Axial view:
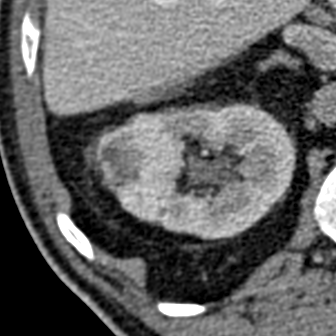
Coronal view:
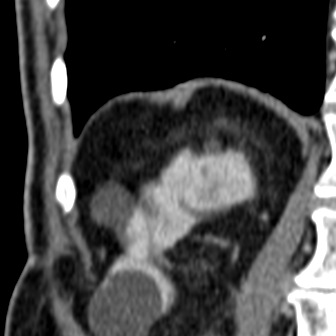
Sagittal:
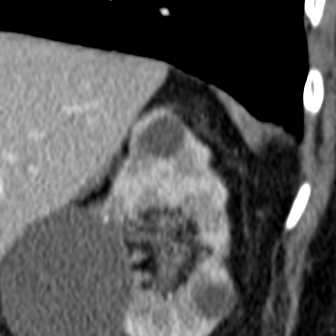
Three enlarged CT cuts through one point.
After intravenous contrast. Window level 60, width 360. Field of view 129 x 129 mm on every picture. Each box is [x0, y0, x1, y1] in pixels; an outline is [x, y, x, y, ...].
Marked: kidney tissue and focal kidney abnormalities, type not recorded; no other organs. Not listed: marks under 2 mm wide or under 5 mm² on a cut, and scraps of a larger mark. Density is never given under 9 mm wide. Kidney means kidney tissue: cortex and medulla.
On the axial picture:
Right kidney tissue: [90, 102, 299, 241].
Focal abnormality of the right kidney, lateral part, 21 x 17 mm, at [100, 130, 146, 188]; average density 50 HU, lower than the kidney tissue beside it (about 120 HU).
Focal abnormality of the right kidney, at [104, 218, 121, 233]; only its edge is cut here.
Focal abnormality of the right kidney, at [151, 218, 166, 228]; smaller than 5 mm in this plane.
Right renal focal abnormality, at [156, 204, 168, 217]; smaller than 5 mm in this plane.
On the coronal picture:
Right kidney tissue: outline [231, 148, 236, 148, 239, 151, 252, 174, 253, 198, 242, 204, 234, 204, 221, 210, 209, 212, 198, 220, 196, 225, 180, 238, 175, 246, 175, 249, 162, 253, 162, 259, 168, 264, 165, 268, 165, 273, 169, 290, 172, 295, 172, 301, 166, 310, 161, 312, 163, 299, 158, 288, 149, 275, 139, 270, 119, 270, 115, 273, 109, 273, 112, 264, 128, 248, 124, 242, 129, 230, 128, 221, 133, 211, 139, 204, 139, 201, 145, 199, 149, 195, 150, 190, 148, 186, 160, 182, 156, 180, 156, 174, 169, 162, 172, 157, 184, 156, 188, 159, 191, 157, 210, 157, 225, 149].
- Right renal focal abnormality, at [86, 268, 166, 335]; cut off by the picture's edge.
- 20 x 17 mm focal abnormality of the right kidney, lateral part, at [88, 178, 136, 233].
- Right renal focal abnormality, at [191, 151, 206, 160]; only its edge is cut here.
- Right renal focal abnormality, at [202, 139, 224, 151].
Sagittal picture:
Right kidney tissue: outline [167, 104, 177, 104, 177, 115, 168, 111, 157, 116, 139, 135, 132, 151, 132, 154, 135, 159, 156, 157, 168, 160, 175, 156, 186, 143, 184, 133, 185, 126, 193, 130, 208, 144, 211, 151, 210, 162, 224, 175, 224, 179, 221, 182, 226, 185, 229, 198, 227, 205, 229, 213, 229, 249, 225, 264, 231, 280, 224, 285, 217, 285, 215, 283, 210, 285, 194, 295, 190, 299, 190, 301, 193, 307, 203, 315, 212, 317, 214, 319, 222, 318, 223, 324, 206, 335, 122, 335, 124, 313, 132, 298, 134, 267, 137, 267, 146, 276, 147, 280, 142, 284, 142, 287, 144, 289, 152, 293, 171, 293, 184, 283, 190, 273, 193, 263, 210, 253, 197, 249, 199, 241, 198, 226, 189, 222, 184, 216, 173, 215, 165, 211, 159, 211, 154, 214, 142, 215, 131, 224, 106, 223, 102, 219, 102, 205, 105, 202, 111, 186, 116, 178, 119, 166, 125, 156, 128, 142, 132, 136, 136, 124, 147, 110, 150, 110, 154, 107, 162, 107] (partly outside the picture).
- Right renal focal abnormality, outline [96, 200, 104, 201, 102, 206, 102, 218, 105, 222, 131, 224, 129, 227, 124, 227, 117, 236, 118, 241, 134, 271, 132, 299, 125, 311, 122, 335, 15, 335, 1, 312, 0, 305, 0, 264, 11, 247, 15, 236, 27, 224, 51, 215, 63, 207, 68, 205, 79, 207, 85, 206]; cut off by the picture's edge.
- 24 x 17 mm focal abnormality of the right kidney, at [130, 108, 188, 162].
- 19 x 14 mm focal abnormality of the right kidney, posterior part, at [188, 280, 241, 321].